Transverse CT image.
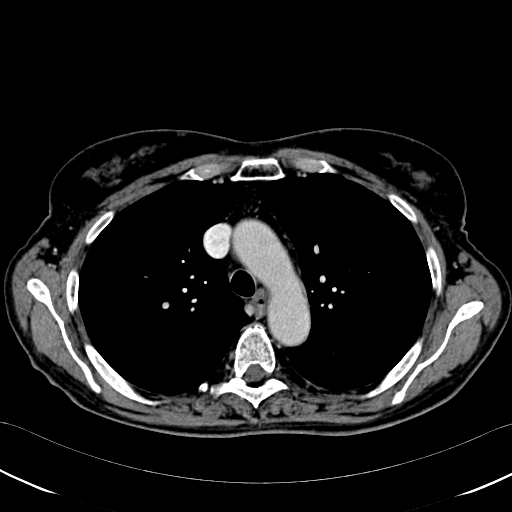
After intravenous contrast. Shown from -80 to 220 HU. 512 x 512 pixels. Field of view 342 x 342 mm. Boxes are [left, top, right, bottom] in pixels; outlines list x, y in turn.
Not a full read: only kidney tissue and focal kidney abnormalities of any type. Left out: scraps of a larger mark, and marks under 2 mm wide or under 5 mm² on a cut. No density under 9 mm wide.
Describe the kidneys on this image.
The slice lies above the level of the kidneys, by about 19 cm; no kidney tissue is cut.